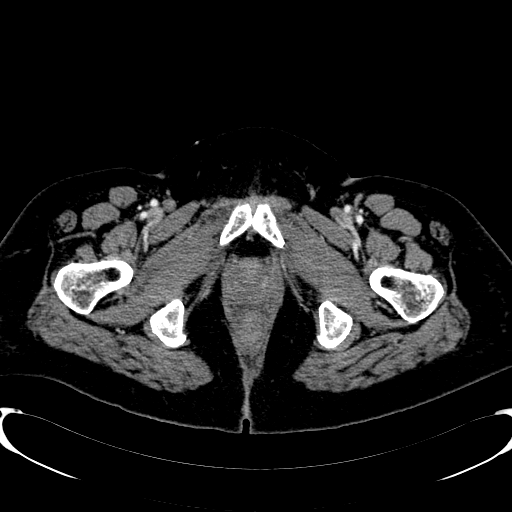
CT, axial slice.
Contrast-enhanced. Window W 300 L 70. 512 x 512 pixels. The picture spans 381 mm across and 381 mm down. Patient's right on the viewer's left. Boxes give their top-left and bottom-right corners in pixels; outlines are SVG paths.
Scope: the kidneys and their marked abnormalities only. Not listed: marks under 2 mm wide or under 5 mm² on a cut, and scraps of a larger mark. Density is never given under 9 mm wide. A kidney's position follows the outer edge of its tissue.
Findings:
The slice lies below the level of the kidneys, by about 20 cm; no kidney tissue is cut.